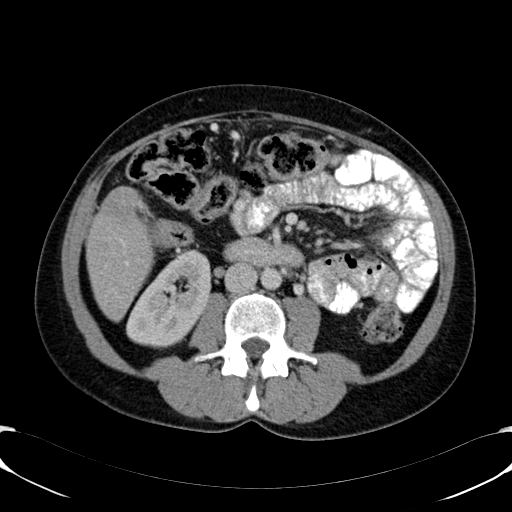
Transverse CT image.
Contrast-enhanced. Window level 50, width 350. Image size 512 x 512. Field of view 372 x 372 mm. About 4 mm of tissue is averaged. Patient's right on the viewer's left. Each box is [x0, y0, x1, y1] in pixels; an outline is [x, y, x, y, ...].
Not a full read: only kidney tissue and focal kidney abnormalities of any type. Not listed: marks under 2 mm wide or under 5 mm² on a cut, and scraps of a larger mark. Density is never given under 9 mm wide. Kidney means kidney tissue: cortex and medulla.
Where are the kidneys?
Right kidney tissue: outline [191, 250, 199, 251, 205, 254, 211, 266, 211, 294, 209, 294, 206, 308, 201, 318, 193, 329, 180, 342, 171, 347, 141, 345, 130, 337, 128, 338, 126, 334, 126, 325, 130, 312, 133, 309, 133, 306, 137, 299, 173, 258, 181, 253]. The left kidney ends at about this level.
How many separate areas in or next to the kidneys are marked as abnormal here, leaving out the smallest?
None.
The right kidney shows no marked focal abnormality here.